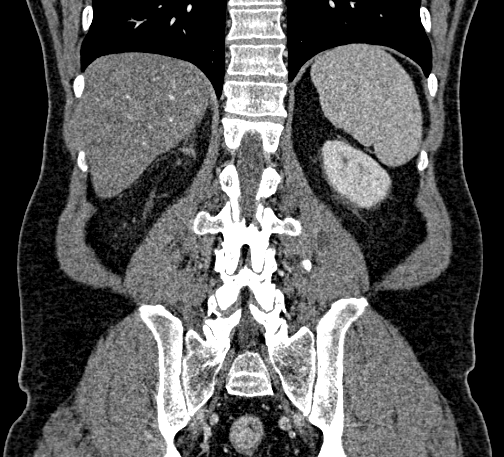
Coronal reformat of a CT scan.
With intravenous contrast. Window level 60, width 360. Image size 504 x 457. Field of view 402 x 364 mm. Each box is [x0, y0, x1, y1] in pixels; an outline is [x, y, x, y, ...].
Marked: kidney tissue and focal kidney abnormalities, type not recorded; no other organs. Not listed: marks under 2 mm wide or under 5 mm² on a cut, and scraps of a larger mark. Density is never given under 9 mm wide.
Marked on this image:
The right kidney is not seen on this cut. The left renal parenchyma is at [320, 138, 393, 209].
The left kidney shows no marked focal lesion here.